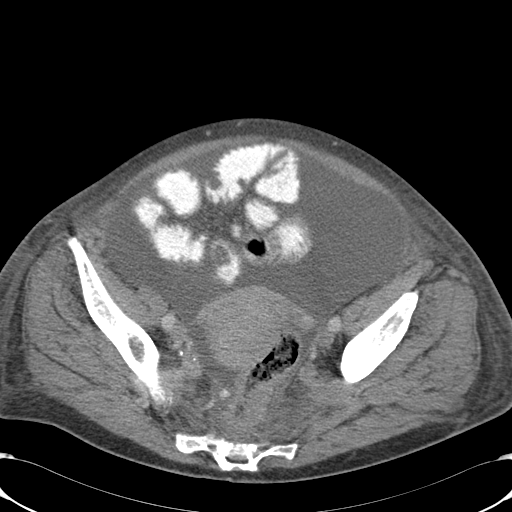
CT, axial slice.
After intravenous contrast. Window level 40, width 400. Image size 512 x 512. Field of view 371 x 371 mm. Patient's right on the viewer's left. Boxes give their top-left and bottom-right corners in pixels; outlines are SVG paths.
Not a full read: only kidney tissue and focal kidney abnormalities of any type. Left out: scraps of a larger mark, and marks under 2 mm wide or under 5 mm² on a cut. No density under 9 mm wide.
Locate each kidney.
The slice lies below the level of the kidneys, by roughly 10 cm; no kidney tissue is cut.
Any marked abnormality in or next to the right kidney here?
No.
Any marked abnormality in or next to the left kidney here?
No.